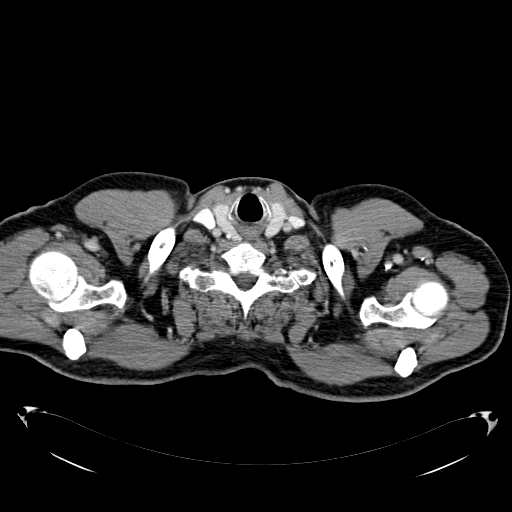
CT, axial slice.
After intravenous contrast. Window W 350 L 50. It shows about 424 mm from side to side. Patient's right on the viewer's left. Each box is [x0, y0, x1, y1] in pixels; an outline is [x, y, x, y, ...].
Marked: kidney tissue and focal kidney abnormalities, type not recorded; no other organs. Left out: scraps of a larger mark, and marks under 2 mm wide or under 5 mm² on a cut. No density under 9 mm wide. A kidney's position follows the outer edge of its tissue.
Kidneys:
The slice lies above the level of the kidney, by about 29 cm; no kidney tissue is cut.